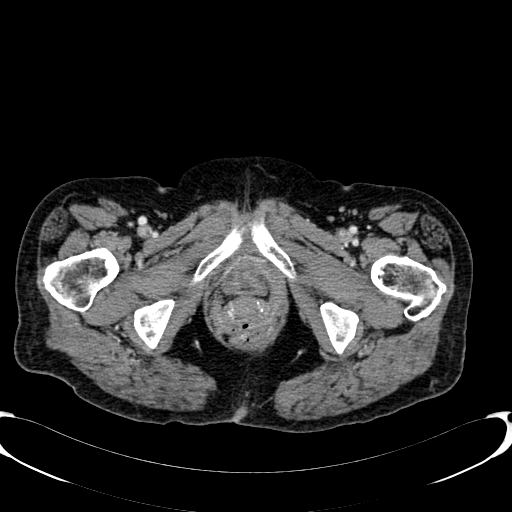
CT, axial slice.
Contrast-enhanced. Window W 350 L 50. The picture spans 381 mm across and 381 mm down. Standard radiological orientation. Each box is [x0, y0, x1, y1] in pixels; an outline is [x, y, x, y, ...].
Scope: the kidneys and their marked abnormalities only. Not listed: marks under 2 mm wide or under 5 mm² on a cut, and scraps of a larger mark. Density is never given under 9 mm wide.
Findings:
This slice is roughly 17 cm below the level of the kidney and shows no kidney.